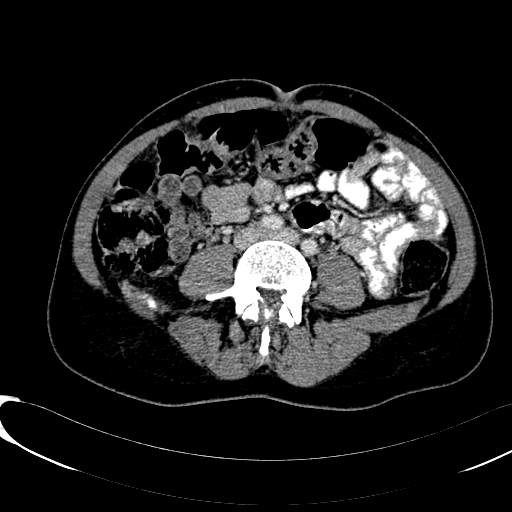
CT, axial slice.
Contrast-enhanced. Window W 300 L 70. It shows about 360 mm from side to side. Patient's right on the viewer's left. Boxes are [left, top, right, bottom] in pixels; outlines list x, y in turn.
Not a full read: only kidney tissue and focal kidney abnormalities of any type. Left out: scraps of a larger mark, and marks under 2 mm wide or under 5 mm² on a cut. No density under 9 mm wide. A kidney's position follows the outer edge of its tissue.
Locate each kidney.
This slice is less than 3 cm below the level of the kidneys and shows no kidney.
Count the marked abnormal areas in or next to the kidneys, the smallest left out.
None.